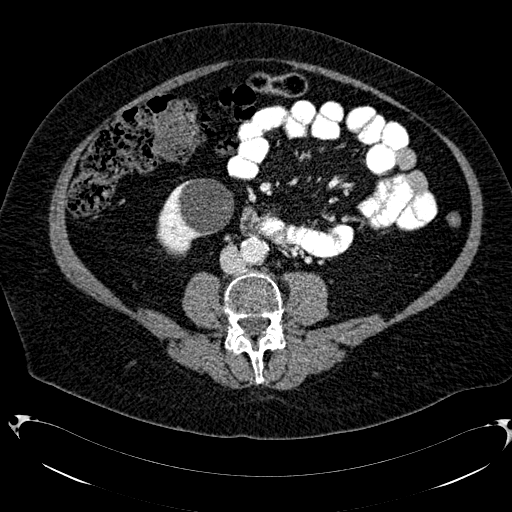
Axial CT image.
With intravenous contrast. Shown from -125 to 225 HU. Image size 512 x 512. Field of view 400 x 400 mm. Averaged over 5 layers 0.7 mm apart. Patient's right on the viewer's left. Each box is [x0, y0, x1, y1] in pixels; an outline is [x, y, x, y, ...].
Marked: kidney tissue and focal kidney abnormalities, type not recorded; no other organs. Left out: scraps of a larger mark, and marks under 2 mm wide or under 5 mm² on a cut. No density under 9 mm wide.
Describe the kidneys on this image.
Right kidney tissue: outline [190, 180, 191, 181, 179, 196, 179, 211, 185, 222, 191, 229, 198, 232, 206, 233, 196, 236, 190, 242, 188, 249, 183, 254, 177, 254, 168, 250, 161, 243, 158, 234, 158, 223, 171, 194, 178, 187]. The left kidney is not seen on this cut.
44 by 41 mm focal lesion of the right kidney, anteromedial part, outline [196, 180, 208, 180, 217, 182, 223, 185, 230, 192, 233, 198, 233, 213, 231, 218, 226, 222, 223, 227, 216, 231, 197, 232, 190, 229, 179, 212, 179, 195, 190, 182]; mean about 10 HU, near water density.